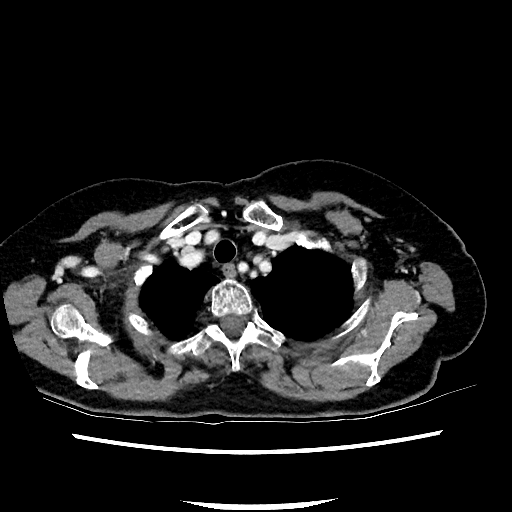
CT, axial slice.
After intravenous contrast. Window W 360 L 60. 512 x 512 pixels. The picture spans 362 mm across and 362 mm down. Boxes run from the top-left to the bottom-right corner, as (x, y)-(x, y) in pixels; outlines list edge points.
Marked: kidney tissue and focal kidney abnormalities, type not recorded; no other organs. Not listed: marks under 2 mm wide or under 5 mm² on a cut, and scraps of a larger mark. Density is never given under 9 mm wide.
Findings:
The slice lies above the level of the kidneys, by about 24 cm; no kidney tissue is cut.